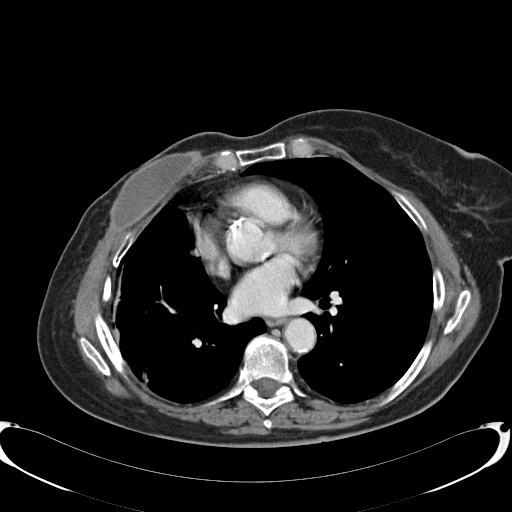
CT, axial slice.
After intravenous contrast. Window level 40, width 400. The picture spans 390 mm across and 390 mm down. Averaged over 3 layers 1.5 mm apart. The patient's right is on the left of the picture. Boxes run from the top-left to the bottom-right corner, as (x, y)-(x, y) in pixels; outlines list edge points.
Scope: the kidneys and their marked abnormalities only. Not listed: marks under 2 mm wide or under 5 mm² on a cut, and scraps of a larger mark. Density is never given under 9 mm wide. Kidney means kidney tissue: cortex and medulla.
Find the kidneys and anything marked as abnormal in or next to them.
This slice is about 12 cm above the level of the kidney and shows no kidney.